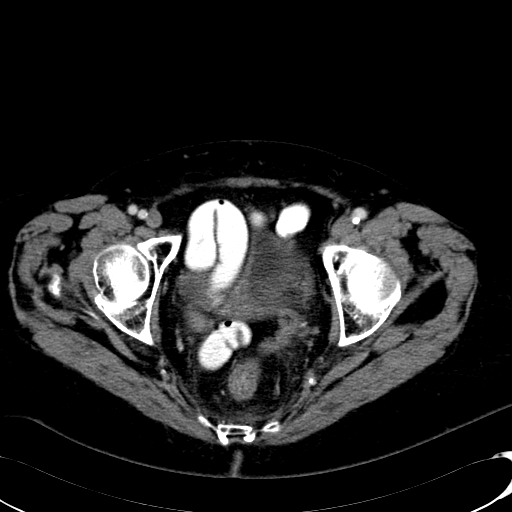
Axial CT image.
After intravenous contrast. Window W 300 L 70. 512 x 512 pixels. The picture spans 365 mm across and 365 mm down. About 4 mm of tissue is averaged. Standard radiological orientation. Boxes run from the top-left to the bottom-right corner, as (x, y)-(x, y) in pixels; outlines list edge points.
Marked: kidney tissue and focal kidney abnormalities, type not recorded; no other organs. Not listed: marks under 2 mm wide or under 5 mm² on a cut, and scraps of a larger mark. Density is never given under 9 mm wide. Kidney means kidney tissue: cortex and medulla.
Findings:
This slice is roughly 13 cm below the level of the kidneys and shows no kidney.